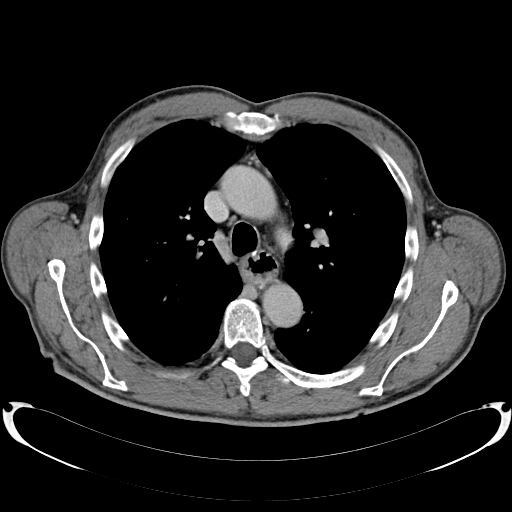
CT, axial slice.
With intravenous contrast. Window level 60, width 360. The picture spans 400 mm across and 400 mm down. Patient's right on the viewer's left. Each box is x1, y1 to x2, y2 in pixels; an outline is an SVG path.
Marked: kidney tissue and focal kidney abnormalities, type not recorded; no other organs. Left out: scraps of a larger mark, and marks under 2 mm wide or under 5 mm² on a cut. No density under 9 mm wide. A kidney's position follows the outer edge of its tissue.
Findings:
This slice is about 12 cm above the level of the kidneys and shows no kidney.